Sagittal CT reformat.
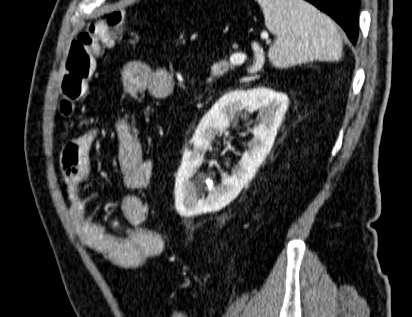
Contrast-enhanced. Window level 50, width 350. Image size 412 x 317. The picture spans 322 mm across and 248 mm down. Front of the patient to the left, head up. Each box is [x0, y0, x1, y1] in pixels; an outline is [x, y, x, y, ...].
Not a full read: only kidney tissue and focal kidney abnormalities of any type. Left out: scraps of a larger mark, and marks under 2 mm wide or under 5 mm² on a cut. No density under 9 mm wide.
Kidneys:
Left kidney tissue: outline [259, 86, 267, 86, 273, 90, 282, 92, 286, 94, 289, 98, 289, 105, 287, 107, 285, 117, 278, 130, 273, 146, 268, 156, 257, 170, 248, 186, 223, 209, 221, 209, 217, 213, 205, 213, 203, 215, 196, 215, 195, 217, 182, 217, 177, 213, 175, 209, 174, 198, 175, 180, 182, 162, 182, 148, 186, 146, 190, 150, 193, 147, 191, 144, 185, 144, 193, 137, 195, 129, 199, 124, 200, 119, 208, 112, 208, 110, 218, 98, 229, 90, 252, 90].
| Finding | Site and notes | Size | Density | Location |
|---|---|---|---|---|
| focal abnormality, left kidney | seen only at its margin on this cut | - | - | [185, 143, 194, 151] |